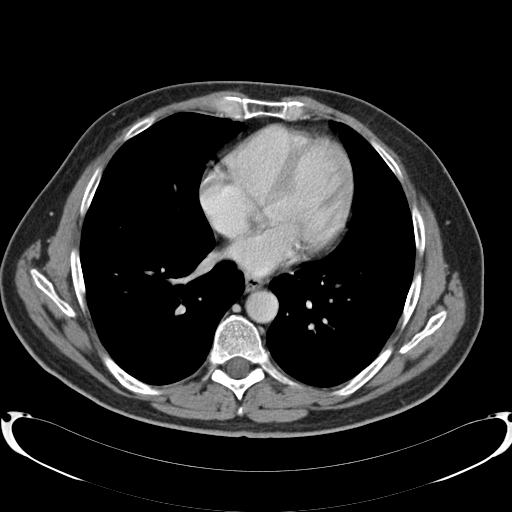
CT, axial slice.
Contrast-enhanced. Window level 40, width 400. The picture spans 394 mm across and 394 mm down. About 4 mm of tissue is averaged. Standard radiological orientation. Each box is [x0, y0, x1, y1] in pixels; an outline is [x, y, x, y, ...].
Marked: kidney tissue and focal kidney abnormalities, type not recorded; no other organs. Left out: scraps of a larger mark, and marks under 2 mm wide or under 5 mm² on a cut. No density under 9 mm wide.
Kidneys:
The slice lies above the level of the kidneys, by roughly 10 cm; no kidney tissue is cut.